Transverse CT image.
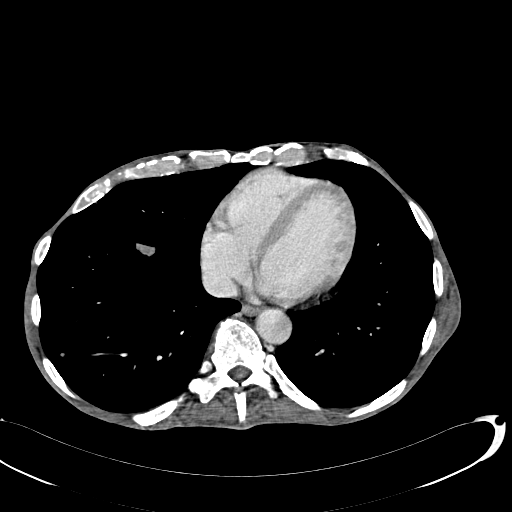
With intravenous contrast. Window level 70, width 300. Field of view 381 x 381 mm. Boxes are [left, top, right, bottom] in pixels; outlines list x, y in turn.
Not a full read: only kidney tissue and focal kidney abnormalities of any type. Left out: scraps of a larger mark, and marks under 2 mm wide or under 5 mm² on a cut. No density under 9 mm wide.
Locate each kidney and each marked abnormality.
No kidney is on this slice, which lies about 12 cm above the level of the kidney.